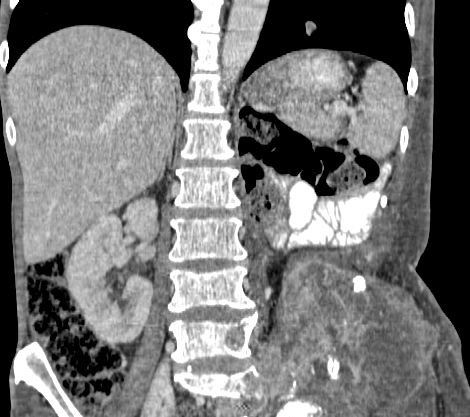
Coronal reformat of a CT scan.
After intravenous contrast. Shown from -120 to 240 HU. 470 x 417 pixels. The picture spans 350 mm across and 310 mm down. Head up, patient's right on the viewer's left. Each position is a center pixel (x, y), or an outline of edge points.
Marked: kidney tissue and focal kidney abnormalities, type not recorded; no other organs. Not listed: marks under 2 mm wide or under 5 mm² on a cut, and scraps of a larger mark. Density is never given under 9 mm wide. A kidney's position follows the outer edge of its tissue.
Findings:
Right kidney tissue: outline (139, 200) (154, 200) (156, 202) (155, 204) (157, 206) (157, 214) (155, 217) (155, 227) (153, 229) (153, 232) (149, 238) (142, 238) (138, 236) (135, 232) (124, 231) (122, 233) (122, 238) (119, 245) (120, 251) (115, 256) (112, 257) (113, 259) (116, 261) (115, 265) (104, 274) (104, 279) (106, 285) (112, 288) (109, 295) (111, 301) (117, 302) (120, 308) (127, 307) (128, 300) (126, 298) (123, 298) (122, 293) (127, 285) (127, 279) (131, 276) (140, 276) (142, 278) (145, 278) (152, 284) (152, 302) (150, 305) (149, 314) (140, 333) (132, 341) (128, 341) (126, 343) (108, 343) (96, 334) (93, 326) (74, 300) (68, 277) (66, 274) (68, 262) (79, 240) (88, 231) (90, 226) (96, 220) (103, 218) (105, 216) (116, 216) (119, 218) (122, 228) (123, 230) (128, 223) (128, 206). The left kidney is not seen on this cut.
No focal abnormality is marked in the right kidney on this image.